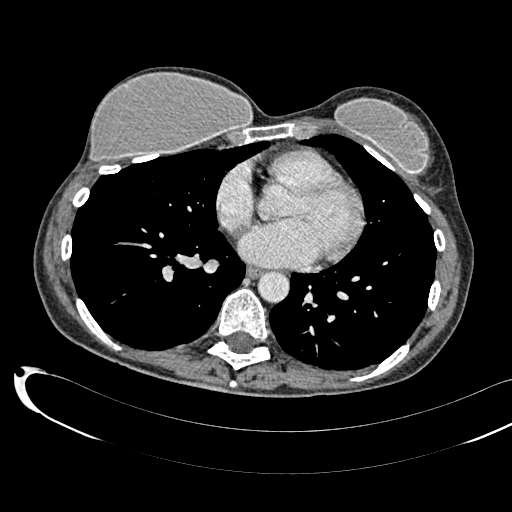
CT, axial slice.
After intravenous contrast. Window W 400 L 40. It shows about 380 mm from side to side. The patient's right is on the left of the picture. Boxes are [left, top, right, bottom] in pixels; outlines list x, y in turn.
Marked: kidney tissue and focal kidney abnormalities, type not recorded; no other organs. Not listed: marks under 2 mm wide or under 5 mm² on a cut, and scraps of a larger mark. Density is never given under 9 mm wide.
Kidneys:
This slice is about 8 cm above the level of the kidneys and shows no kidney.